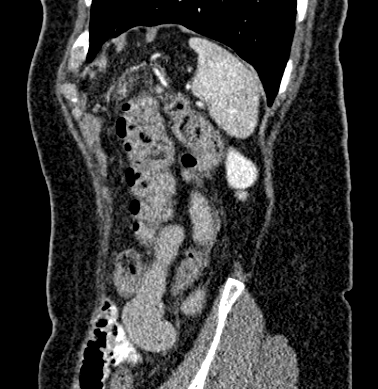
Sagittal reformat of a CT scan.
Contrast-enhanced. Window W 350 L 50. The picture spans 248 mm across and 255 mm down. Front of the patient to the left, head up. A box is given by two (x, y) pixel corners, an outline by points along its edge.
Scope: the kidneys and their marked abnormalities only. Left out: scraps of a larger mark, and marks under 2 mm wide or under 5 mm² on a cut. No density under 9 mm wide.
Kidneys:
Left kidney tissue: (224, 146)-(259, 201).
No focal abnormality is marked in the left kidney on this image.